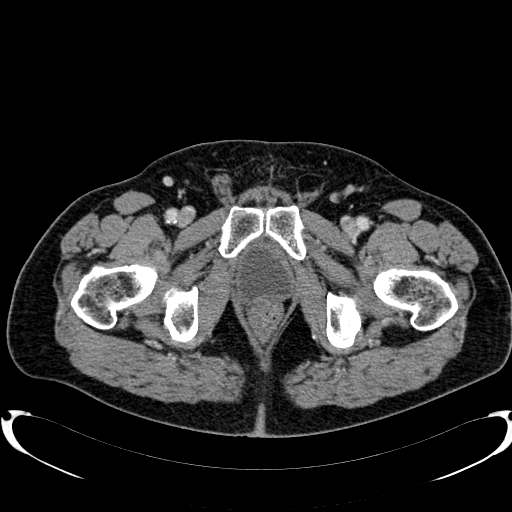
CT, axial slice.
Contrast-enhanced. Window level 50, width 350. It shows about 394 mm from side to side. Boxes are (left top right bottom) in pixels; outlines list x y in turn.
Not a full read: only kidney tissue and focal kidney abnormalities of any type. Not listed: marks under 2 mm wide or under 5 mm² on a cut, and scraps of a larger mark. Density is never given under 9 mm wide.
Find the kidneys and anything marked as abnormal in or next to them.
No kidney is on this slice, which lies roughly 20 cm below the level of the kidneys.